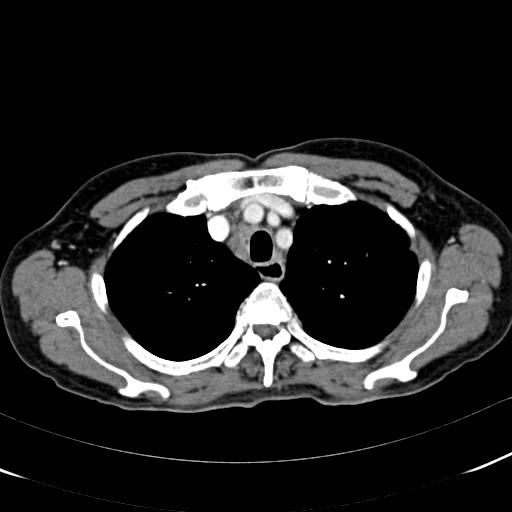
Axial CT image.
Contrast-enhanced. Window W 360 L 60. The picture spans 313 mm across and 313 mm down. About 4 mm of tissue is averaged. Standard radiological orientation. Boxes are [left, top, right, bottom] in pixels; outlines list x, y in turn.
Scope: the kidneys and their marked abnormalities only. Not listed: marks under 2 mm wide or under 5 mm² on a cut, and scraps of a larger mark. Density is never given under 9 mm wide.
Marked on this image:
This slice is about 18 cm above the level of the kidneys and shows no kidney.